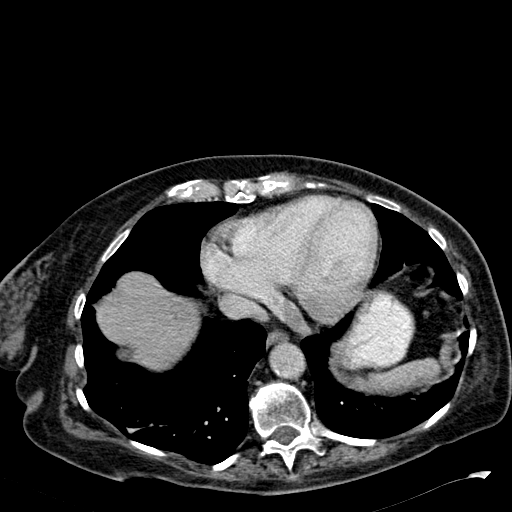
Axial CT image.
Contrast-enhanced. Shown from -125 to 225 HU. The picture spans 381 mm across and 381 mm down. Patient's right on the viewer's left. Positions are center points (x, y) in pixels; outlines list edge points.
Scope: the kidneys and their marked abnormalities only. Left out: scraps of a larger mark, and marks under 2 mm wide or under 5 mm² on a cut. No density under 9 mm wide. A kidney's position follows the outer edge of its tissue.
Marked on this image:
This slice is roughly 3 cm above the level of the kidneys and shows no kidney.